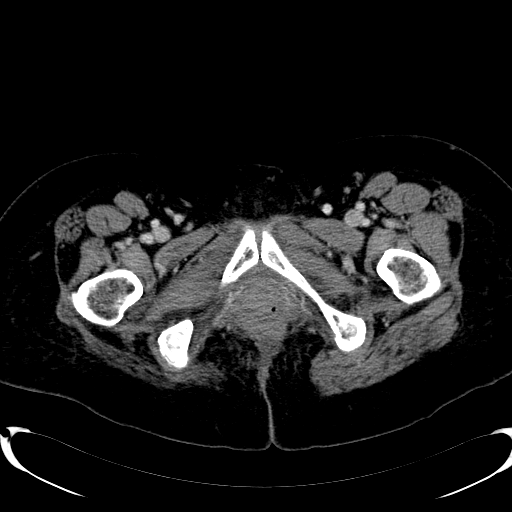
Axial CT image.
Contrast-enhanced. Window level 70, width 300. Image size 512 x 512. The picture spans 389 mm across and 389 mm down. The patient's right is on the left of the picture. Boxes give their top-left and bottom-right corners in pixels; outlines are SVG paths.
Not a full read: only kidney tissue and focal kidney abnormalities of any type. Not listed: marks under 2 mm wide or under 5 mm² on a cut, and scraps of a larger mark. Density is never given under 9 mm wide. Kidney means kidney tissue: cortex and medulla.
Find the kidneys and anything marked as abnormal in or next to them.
This slice is about 22 cm below the level of the kidneys and shows no kidney.